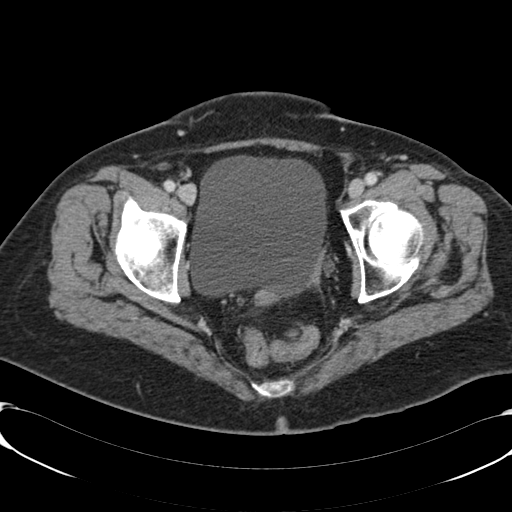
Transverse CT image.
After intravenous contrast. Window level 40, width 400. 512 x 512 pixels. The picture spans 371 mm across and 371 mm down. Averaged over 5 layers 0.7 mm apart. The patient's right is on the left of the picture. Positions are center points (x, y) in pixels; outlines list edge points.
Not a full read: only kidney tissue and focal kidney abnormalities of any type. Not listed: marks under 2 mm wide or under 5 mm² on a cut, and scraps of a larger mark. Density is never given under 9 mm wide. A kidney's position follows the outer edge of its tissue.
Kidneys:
This slice is roughly 15 cm below the level of the kidneys and shows no kidney.